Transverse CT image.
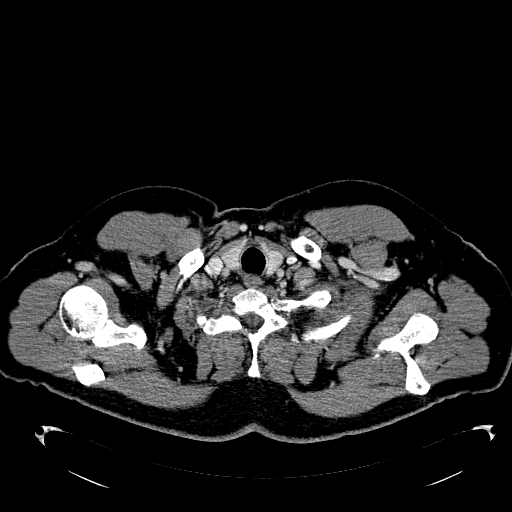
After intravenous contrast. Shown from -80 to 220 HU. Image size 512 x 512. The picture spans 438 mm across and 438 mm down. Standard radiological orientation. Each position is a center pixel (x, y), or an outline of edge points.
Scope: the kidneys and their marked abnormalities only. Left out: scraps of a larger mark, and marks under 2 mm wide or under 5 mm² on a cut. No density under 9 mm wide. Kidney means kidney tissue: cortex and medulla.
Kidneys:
No kidney is on this slice, which lies about 28 cm above the level of the kidneys.